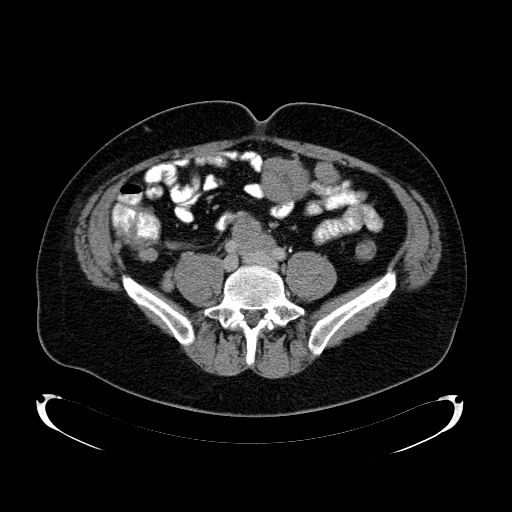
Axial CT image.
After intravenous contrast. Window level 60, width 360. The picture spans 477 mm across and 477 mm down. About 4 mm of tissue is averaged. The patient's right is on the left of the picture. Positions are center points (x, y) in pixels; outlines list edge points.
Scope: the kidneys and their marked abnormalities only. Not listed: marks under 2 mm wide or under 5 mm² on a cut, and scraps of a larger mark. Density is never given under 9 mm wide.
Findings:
No kidney is on this slice, which lies roughly 6 cm below the level of the kidneys.